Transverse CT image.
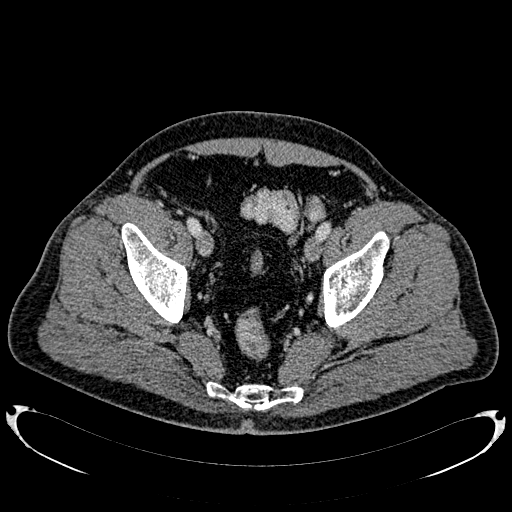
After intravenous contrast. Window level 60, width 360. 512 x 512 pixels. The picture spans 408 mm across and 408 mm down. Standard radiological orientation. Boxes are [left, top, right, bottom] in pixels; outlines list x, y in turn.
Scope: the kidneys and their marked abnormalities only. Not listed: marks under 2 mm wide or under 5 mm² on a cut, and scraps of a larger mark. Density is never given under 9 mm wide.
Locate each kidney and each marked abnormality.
This slice is about 10 cm below the level of the kidneys and shows no kidney.